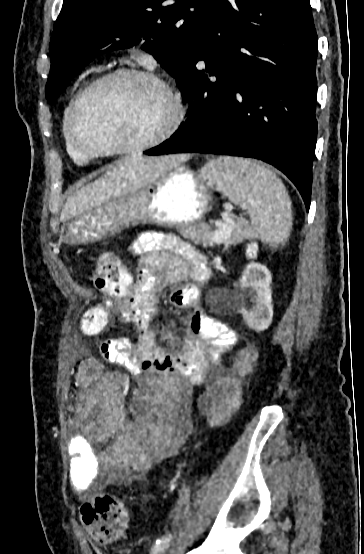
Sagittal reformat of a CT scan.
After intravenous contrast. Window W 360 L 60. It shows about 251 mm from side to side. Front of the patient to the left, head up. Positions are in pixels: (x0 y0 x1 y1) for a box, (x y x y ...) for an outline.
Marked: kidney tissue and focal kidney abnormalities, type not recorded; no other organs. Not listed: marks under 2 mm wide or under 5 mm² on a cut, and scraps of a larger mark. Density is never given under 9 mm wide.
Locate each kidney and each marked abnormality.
Left kidney tissue: in two parts, outline (252 260 263 267 265 267 271 278 271 323 266 328 261 330 251 327 248 324 245 315 242 313 242 305 250 304 252 302 252 297 250 293 247 290 237 288 234 285 234 282 236 282 241 276 245 265) and (245 240 258 261).
No abnormality is recorded in the left kidney on this cut.